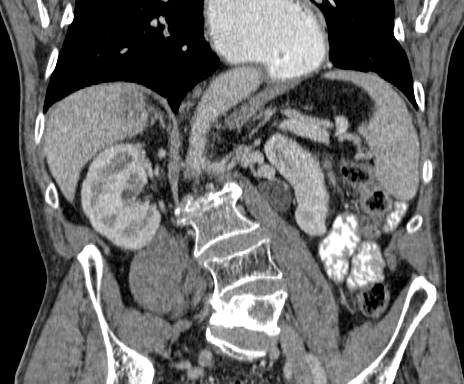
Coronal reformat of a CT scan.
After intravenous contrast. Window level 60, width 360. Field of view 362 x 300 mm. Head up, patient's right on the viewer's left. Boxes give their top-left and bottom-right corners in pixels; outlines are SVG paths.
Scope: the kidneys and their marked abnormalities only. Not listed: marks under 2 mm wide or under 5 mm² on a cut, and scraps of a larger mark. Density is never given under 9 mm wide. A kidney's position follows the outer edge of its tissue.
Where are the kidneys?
Right kidney x1=80 y1=142 x2=162 y2=254. Left kidney x1=263 y1=131 x2=331 y2=238.
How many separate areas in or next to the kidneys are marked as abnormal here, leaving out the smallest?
None.
No focal abnormality is marked in either kidney on this image.